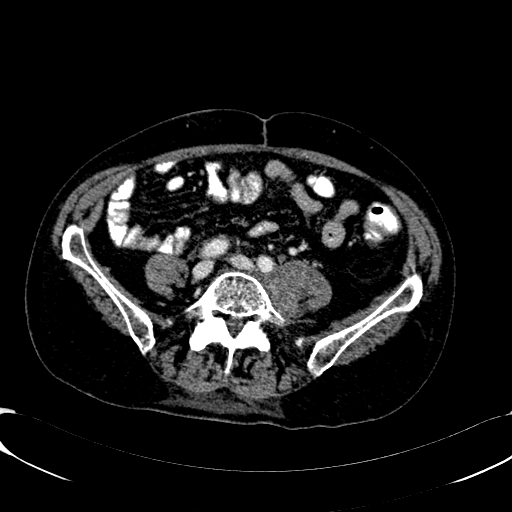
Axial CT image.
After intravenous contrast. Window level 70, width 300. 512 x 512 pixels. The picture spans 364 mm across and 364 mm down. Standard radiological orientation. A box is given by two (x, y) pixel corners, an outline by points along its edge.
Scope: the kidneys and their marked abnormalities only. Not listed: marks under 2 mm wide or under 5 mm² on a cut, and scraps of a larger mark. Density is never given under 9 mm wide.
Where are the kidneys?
This slice is about 3 cm below the level of the kidneys and shows no kidney.
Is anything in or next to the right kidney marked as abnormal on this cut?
No.
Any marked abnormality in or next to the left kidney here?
No.